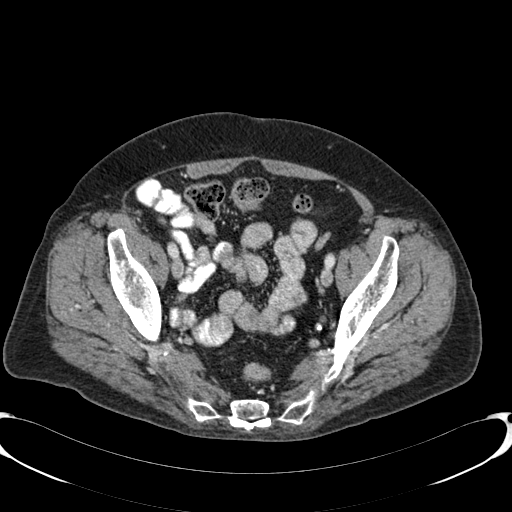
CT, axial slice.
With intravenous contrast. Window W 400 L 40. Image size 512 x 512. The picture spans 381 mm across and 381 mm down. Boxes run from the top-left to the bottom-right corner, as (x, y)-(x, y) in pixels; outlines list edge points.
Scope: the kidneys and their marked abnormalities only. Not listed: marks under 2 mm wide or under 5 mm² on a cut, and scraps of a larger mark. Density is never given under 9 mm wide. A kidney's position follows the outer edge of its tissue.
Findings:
The slice lies below the level of the kidney, by about 9 cm; no kidney tissue is cut.